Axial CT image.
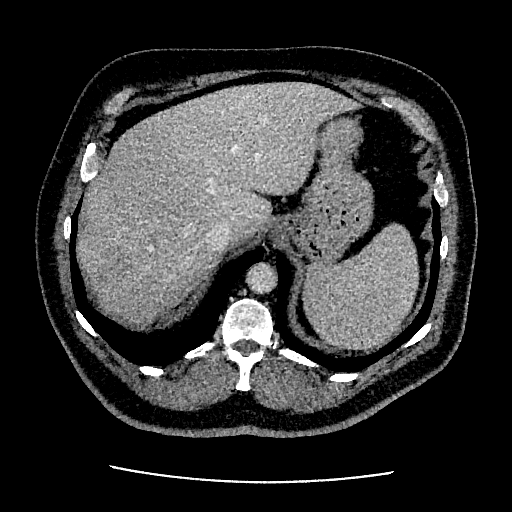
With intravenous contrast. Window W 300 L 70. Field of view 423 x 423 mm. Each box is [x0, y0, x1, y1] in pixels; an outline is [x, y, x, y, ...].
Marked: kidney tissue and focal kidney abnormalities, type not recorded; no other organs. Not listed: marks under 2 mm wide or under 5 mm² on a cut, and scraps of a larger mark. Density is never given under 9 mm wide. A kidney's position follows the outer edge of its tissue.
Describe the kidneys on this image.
The slice lies above the level of the kidneys, by less than 3 cm; no kidney tissue is cut.